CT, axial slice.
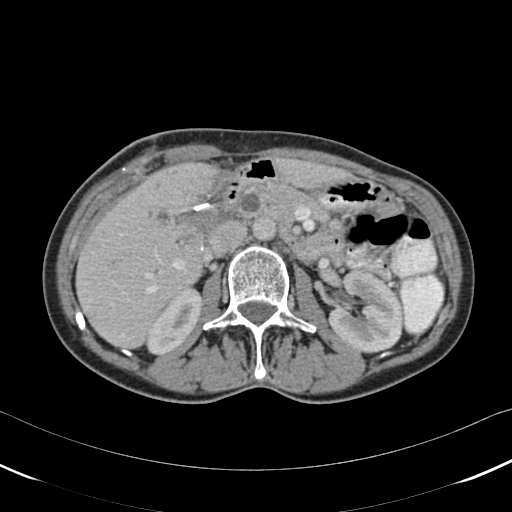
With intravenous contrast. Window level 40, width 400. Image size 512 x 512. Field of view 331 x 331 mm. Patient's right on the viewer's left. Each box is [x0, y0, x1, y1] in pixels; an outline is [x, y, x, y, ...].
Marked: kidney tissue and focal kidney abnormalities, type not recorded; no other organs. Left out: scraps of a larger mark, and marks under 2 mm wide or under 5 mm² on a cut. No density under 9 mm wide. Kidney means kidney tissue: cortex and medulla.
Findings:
The right renal parenchyma is at [145, 286, 203, 356]; the slice crosses its upper third. Left kidney [326, 269, 404, 354], cut through its middle third.
No focal abnormality is marked in either kidney on this image.